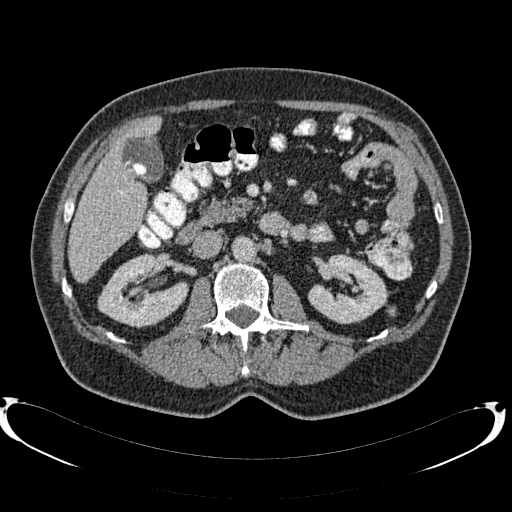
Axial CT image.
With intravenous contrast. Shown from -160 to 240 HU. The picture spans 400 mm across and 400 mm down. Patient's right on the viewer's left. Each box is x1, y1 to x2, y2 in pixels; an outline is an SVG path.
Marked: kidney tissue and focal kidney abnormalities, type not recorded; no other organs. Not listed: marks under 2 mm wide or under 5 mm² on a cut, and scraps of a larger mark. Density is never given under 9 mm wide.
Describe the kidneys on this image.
Right kidney tissue: outline M144 255H152L156 260L158 257L159 265L157 264L148 274L141 276L137 281L129 284L125 295L131 302L135 305H140L152 295L178 285L186 286V294L185 298L178 307L172 313L158 322L148 325H128L114 319L101 311L97 307V302H99L102 292L115 271L128 261Z; the slice crosses its interpolar region. Left kidney tissue: outline M337 255L347 256L366 265L368 268H370L380 276L385 285L387 297L384 304L378 311L362 321L349 324L336 322L321 313L310 303L308 299L309 292L312 288L316 286L324 287L334 297H348L351 299L357 300L361 296L363 290L357 283L356 278L352 274L335 272L331 270L329 265L330 259Z.
| Finding and side | Description | Size on this cut | Attenuation | Position |
|---|---|---|---|---|
| focal lesion, left kidney | only its edge is cut here | - | - | x1=386 y1=302 x2=397 y2=316 |
No focal abnormality is marked in the right kidney on this image.